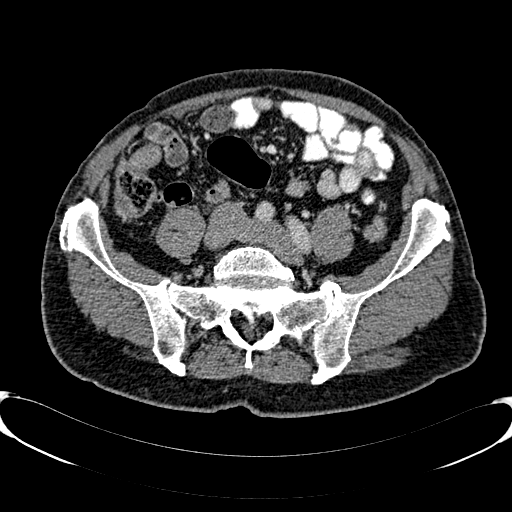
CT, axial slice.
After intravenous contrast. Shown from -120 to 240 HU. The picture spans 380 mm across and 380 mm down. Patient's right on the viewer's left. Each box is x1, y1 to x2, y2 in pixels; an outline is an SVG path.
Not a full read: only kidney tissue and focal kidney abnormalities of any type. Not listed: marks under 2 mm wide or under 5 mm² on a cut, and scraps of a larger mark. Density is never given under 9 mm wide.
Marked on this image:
No kidney is on this slice, which lies about 5 cm below the level of the kidneys.